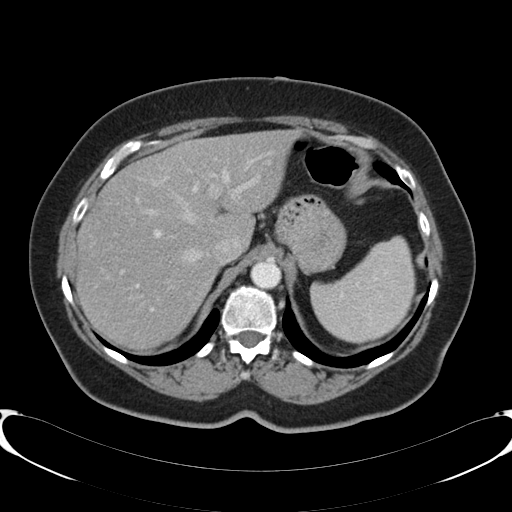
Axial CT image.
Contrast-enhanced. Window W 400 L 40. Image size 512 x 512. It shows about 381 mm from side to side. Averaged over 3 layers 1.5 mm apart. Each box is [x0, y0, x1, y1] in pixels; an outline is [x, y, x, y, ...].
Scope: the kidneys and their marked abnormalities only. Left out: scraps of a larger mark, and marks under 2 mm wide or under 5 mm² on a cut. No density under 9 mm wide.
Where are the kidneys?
This slice is about 3 cm above the level of the kidneys and shows no kidney.
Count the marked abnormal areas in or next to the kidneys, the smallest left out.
None.